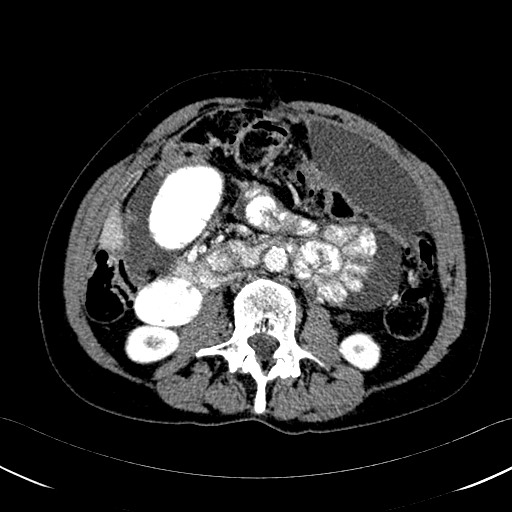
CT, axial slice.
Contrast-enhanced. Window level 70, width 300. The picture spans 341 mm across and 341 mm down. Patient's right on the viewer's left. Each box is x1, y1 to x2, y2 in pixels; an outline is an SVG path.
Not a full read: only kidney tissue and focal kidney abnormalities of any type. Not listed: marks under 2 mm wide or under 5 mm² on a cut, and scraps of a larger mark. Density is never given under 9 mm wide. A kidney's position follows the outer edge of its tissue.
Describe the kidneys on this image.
Right kidney tissue: outline M140 327H160L170 330L178 336V347L176 351L167 358L155 362L134 361L128 354L127 345L130 336L133 332L137 331L134 330Z, at the level of its lower third. Left kidney tissue: outline M353 333H366L367 335L371 336L380 347L381 353L380 360L378 361L377 365L374 368L367 369L366 371H363L362 369L356 368L355 366L351 365L342 356L341 342L347 336L352 335Z, cut through its lower third.
No focal abnormality is marked in either kidney on this image.